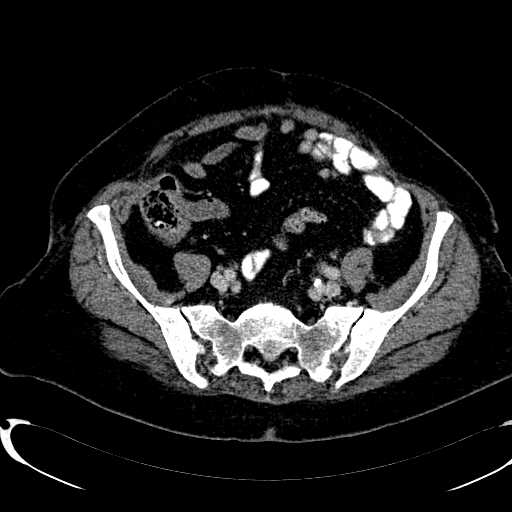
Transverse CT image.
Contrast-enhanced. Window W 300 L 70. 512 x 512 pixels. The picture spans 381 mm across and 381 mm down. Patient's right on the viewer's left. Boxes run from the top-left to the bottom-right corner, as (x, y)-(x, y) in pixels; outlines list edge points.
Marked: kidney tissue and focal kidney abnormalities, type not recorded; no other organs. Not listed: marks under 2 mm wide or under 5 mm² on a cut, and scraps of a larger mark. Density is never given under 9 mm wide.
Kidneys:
No kidney is on this slice, which lies about 6 cm below the level of the kidneys.